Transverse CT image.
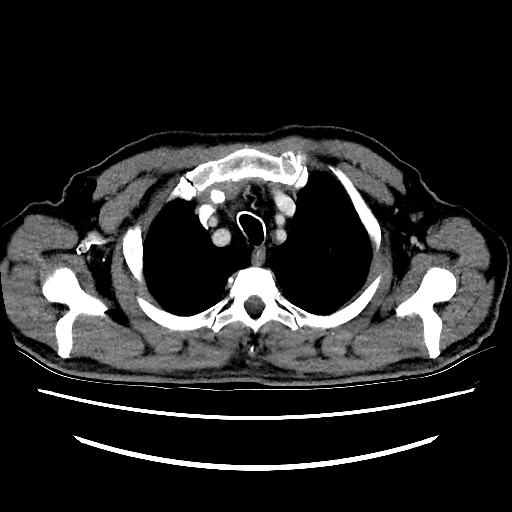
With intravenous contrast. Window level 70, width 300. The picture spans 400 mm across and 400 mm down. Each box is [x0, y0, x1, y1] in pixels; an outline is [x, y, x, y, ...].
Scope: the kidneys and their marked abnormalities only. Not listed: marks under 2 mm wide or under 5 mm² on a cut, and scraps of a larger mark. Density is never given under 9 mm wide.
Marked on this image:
The slice lies above the level of the kidneys, by about 21 cm; no kidney tissue is cut.